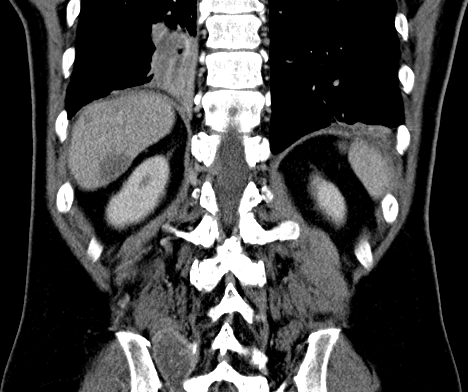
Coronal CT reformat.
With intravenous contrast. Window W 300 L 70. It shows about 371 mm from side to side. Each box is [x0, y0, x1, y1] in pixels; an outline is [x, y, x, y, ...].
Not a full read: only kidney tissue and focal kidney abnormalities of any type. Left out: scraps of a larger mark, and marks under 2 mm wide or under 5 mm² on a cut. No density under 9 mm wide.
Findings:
Right kidney tissue: outline [157, 155, 164, 156, 168, 162, 166, 193, 154, 208, 145, 216, 143, 220, 135, 224, 129, 225, 125, 229, 115, 229, 110, 223, 106, 221, 108, 204, 110, 199, 121, 190, 123, 184, 128, 180, 141, 164]. Left kidney tissue: outline [315, 178, 323, 178, 327, 182, 333, 185, 341, 193, 347, 208, 344, 222, 336, 223, 331, 221, 328, 218, 328, 216, 317, 207, 311, 189, 311, 180].
No focal lesion is recorded in either kidney on this cut.